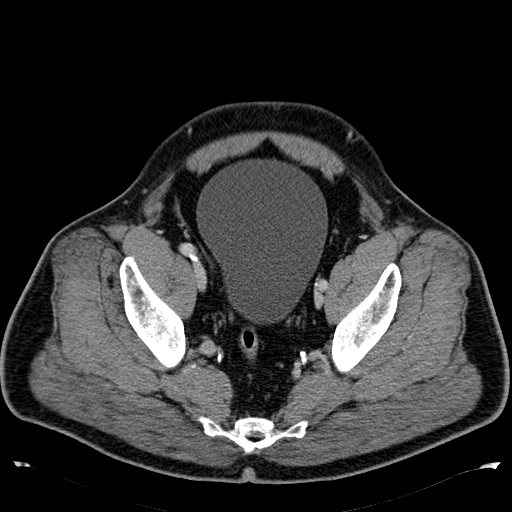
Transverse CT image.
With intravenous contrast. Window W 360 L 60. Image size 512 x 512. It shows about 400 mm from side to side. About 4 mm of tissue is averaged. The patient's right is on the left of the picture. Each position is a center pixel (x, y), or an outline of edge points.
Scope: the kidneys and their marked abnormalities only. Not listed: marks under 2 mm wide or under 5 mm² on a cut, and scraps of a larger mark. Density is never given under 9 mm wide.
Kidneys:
No kidney is on this slice, which lies about 13 cm below the level of the kidneys.